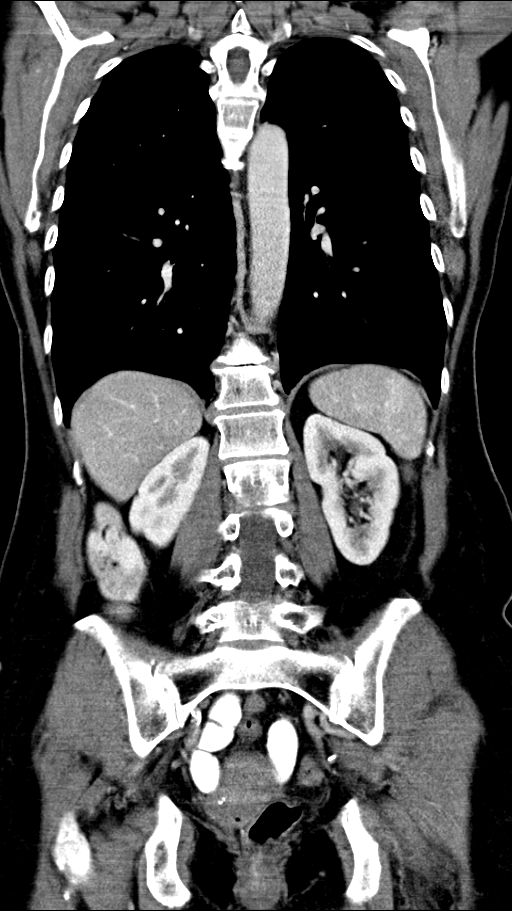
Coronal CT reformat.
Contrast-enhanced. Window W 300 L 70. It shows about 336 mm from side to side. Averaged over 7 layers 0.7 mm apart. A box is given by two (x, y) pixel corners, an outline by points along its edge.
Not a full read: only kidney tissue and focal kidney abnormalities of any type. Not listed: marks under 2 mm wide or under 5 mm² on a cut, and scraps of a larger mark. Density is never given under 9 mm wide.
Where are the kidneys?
Right kidney (127, 433)-(212, 552). The left renal parenchyma is at (301, 412)-(401, 567).
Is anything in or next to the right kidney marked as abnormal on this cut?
No. No focal lesion is recorded in the right kidney on this cut.
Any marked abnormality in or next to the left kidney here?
No. No focal abnormality is marked in the left kidney on this image.